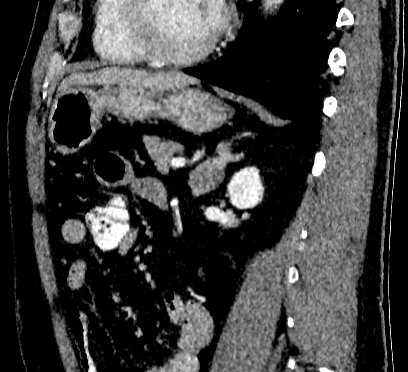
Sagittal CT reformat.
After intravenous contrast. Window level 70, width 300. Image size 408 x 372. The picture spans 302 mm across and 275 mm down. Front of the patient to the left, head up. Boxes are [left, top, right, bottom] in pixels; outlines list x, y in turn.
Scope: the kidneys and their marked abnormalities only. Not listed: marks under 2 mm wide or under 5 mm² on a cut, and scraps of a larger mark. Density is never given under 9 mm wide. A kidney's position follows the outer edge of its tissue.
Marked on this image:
Left kidney [225, 164, 266, 212].
The left kidney shows no marked focal abnormality here.